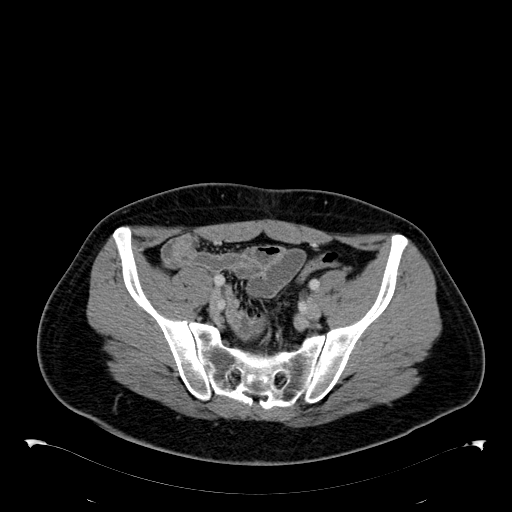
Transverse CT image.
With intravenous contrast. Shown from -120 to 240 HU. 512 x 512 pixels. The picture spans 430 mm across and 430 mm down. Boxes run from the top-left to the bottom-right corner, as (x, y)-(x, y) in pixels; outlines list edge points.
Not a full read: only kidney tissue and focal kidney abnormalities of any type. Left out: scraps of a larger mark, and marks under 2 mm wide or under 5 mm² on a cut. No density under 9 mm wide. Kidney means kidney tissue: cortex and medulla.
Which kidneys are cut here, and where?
This slice is roughly 12 cm below the level of the kidneys and shows no kidney.
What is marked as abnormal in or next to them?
None.